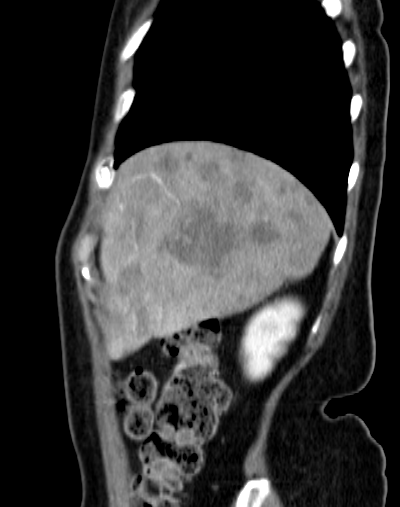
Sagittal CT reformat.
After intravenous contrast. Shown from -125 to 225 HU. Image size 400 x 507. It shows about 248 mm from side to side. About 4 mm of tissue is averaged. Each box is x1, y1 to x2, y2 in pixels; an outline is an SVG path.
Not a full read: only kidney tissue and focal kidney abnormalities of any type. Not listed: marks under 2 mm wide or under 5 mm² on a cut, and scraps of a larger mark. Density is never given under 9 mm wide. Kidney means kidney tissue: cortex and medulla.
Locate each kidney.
Right kidney x1=240 y1=297 x2=305 y2=380.
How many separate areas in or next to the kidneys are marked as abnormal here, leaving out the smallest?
None.
The right kidney shows no marked focal lesion here.